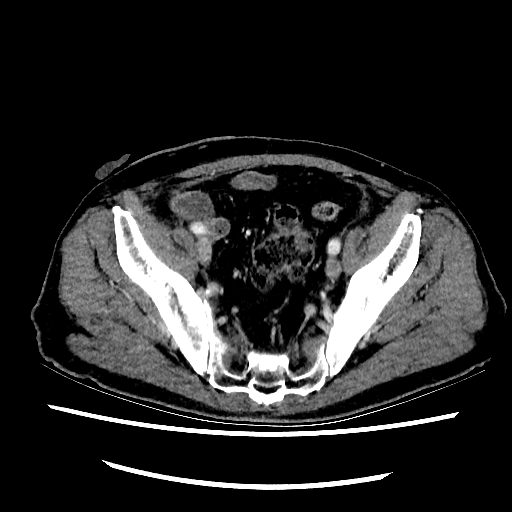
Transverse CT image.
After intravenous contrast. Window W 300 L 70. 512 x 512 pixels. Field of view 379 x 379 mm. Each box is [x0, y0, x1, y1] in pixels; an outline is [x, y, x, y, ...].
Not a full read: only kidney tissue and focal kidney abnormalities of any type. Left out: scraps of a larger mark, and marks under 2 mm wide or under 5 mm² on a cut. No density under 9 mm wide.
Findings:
This slice is about 12 cm below the level of the kidneys and shows no kidney.